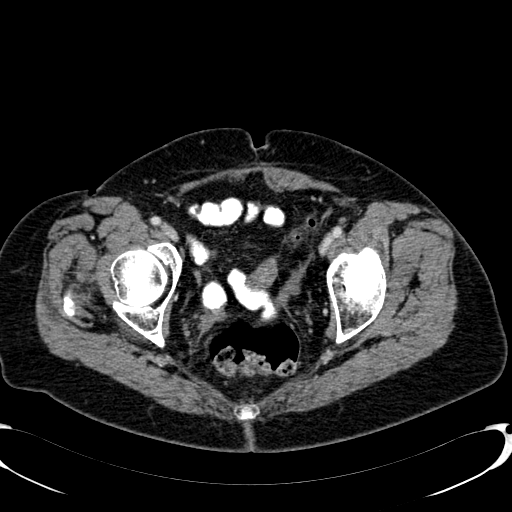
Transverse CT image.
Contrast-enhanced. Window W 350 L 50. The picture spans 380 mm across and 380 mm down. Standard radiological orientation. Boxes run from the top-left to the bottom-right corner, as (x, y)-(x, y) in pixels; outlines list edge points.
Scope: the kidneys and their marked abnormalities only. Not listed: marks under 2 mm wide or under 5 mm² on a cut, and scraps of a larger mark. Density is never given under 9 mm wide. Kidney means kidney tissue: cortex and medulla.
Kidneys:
The slice lies below the level of the kidneys, by roughly 14 cm; no kidney tissue is cut.